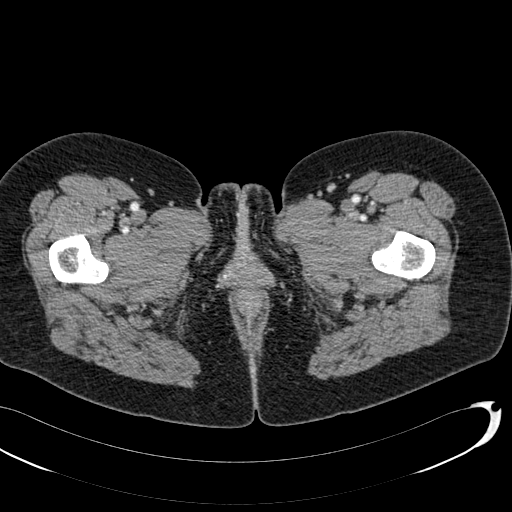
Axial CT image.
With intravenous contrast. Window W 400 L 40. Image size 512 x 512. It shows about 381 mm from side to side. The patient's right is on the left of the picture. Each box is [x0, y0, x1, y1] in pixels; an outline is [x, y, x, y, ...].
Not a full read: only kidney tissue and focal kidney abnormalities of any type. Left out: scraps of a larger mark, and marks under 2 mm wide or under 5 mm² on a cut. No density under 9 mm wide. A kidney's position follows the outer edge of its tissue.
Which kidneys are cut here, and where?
No kidney is on this slice, which lies about 21 cm below the level of the kidneys.
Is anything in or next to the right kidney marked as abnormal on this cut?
No.
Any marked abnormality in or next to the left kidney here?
No.